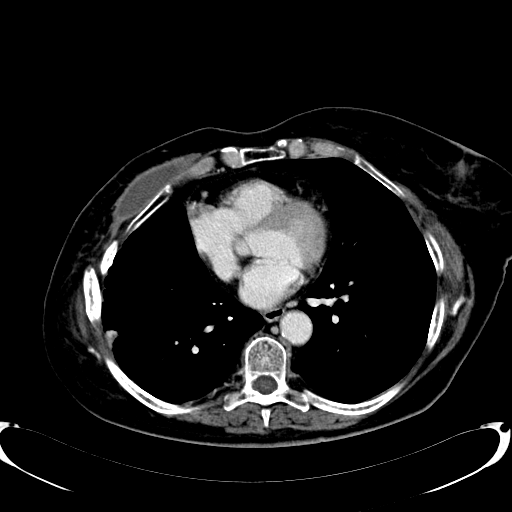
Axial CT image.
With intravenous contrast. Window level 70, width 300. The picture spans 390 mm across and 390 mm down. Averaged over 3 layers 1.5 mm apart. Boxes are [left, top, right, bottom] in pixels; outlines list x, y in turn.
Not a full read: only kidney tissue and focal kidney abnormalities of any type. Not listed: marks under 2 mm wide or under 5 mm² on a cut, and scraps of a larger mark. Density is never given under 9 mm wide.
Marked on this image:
No kidney is on this slice, which lies about 11 cm above the level of the kidney.